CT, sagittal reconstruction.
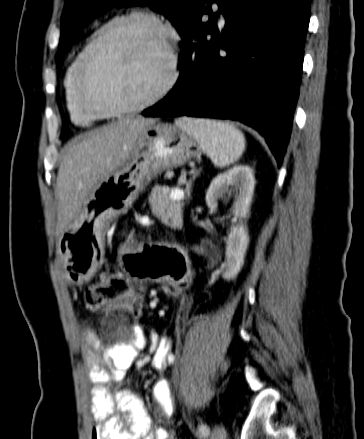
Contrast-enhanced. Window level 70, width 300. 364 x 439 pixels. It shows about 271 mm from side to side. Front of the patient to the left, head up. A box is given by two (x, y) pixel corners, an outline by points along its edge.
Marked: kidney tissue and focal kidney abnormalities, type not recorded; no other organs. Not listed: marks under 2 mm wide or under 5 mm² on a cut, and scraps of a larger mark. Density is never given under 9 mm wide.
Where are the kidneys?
Left kidney tissue: outline (236, 165) (251, 166) (255, 176) (255, 186) (253, 191) (252, 203) (249, 211) (249, 217) (246, 224) (249, 241) (244, 258) (243, 267) (235, 278) (227, 280) (222, 276) (222, 266) (225, 261) (226, 240) (231, 227) (235, 224) (231, 210) (233, 205) (233, 200) (221, 200) (218, 203) (217, 208) (213, 210) (209, 209) (206, 205) (206, 192) (217, 174) (226, 169) (230, 169).
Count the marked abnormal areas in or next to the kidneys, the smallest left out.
None.
No focal abnormality is marked in the left kidney on this image.